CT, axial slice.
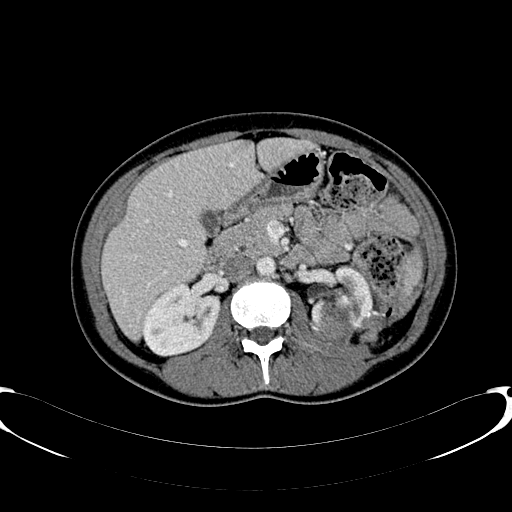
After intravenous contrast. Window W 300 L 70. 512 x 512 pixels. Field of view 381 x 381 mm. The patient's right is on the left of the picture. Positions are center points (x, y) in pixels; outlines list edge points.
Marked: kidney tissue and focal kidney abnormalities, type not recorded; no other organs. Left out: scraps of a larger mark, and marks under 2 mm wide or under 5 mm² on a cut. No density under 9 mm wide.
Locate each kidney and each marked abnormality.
Right kidney tissue: outline (181, 285) (186, 285) (190, 291) (200, 298) (203, 299) (207, 296) (218, 297) (220, 301) (220, 309) (210, 334) (201, 343) (201, 345) (199, 344) (192, 350) (185, 353) (176, 353) (176, 355) (170, 356) (158, 355) (158, 353) (155, 353) (152, 350) (146, 340) (146, 319) (151, 308) (163, 296). Left kidney tissue: outline (338, 268) (353, 269) (362, 276) (369, 287) (371, 296) (371, 307) (369, 312) (358, 327) (352, 326) (349, 322) (348, 314) (344, 309) (331, 306) (327, 306) (324, 309) (322, 313) (323, 323) (312, 323) (314, 306) (319, 301) (322, 300) (328, 301) (332, 305) (334, 304) (336, 302) (337, 297) (344, 290) (342, 286) (336, 280) (336, 270).
| Finding and side | Description | Size on this cut | Attenuation | Position |
|---|---|---|---|---|
| lesion, left kidney | posterior part | 57 by 32 mm | about 60 HU inside, hypodense to the adjacent parenchyma (120 HU) | outline (326, 306) (345, 309) (348, 313) (349, 321) (353, 326) (363, 326) (375, 314) (387, 319) (387, 327) (379, 333) (378, 339) (373, 343) (361, 343) (361, 337) (368, 330) (367, 327) (365, 327) (358, 331) (354, 331) (348, 343) (322, 343) (313, 335) (311, 331) (311, 324) (323, 322) (322, 312) |
No lesion is recorded in the right kidney on this cut.